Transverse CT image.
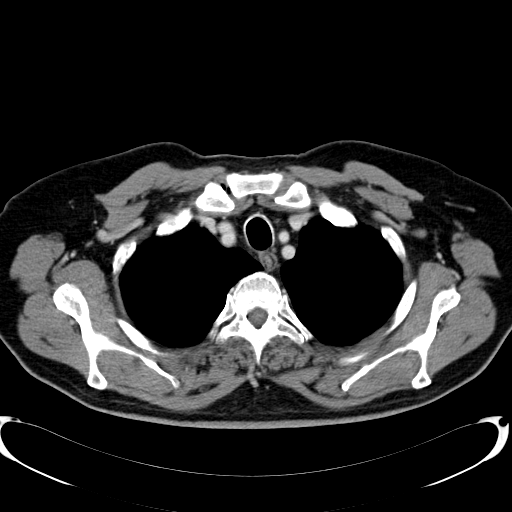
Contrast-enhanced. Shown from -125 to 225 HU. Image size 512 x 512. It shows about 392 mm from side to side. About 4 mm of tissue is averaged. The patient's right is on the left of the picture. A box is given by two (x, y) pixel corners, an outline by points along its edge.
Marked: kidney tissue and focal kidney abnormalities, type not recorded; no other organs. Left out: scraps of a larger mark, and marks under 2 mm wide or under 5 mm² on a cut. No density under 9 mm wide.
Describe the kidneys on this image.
The slice lies above the level of the kidneys, by about 24 cm; no kidney tissue is cut.